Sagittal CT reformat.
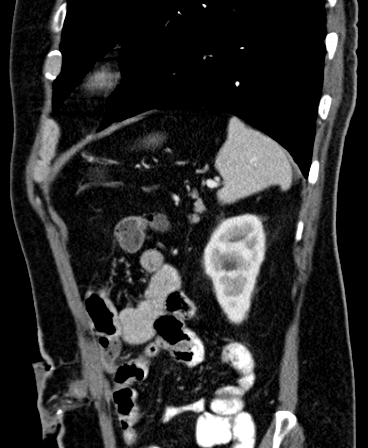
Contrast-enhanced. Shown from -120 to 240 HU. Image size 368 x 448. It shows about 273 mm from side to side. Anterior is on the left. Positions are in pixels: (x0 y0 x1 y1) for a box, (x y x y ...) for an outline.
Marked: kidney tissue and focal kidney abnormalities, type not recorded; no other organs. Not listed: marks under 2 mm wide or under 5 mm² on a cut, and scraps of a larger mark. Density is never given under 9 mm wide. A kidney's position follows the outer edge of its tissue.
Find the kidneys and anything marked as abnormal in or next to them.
Left kidney (201 212 268 326).
No focal abnormality is marked in the left kidney on this image.